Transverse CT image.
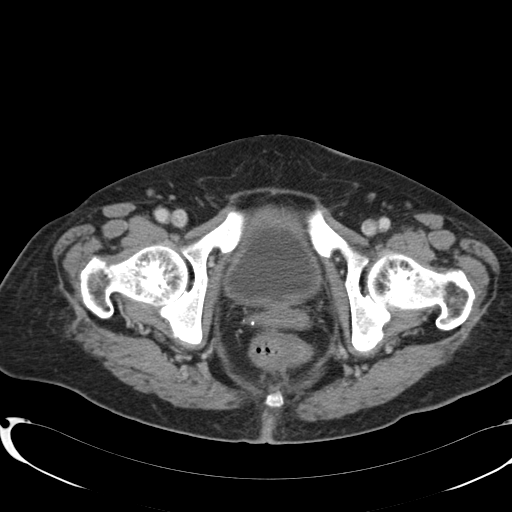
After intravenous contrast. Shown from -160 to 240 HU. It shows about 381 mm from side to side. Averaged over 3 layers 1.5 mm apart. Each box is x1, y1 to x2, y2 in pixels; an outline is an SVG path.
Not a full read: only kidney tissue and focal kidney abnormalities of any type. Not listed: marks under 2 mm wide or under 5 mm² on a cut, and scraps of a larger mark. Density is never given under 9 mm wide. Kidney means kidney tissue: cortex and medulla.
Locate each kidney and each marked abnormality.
This slice is about 16 cm below the level of the kidneys and shows no kidney.